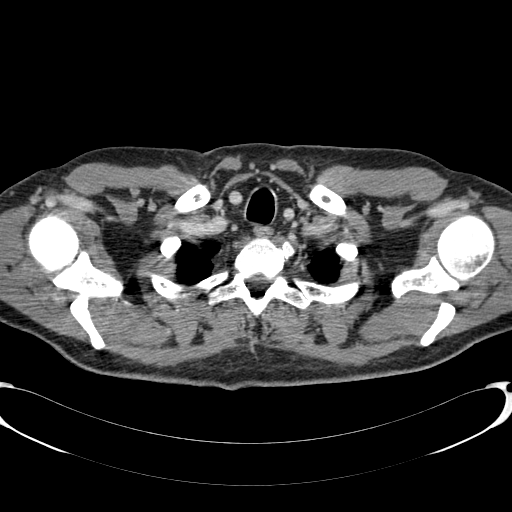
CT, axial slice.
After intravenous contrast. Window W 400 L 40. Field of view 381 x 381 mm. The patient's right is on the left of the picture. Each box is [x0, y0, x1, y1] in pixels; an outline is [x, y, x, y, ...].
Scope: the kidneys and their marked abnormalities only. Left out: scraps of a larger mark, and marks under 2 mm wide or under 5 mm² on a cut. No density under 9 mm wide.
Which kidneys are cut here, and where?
The slice lies above the level of the kidneys, by roughly 23 cm; no kidney tissue is cut.
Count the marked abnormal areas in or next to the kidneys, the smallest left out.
None.